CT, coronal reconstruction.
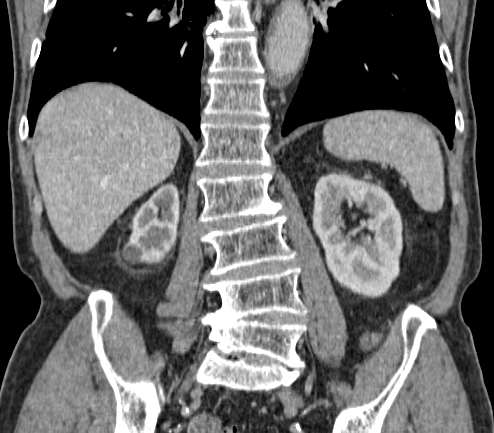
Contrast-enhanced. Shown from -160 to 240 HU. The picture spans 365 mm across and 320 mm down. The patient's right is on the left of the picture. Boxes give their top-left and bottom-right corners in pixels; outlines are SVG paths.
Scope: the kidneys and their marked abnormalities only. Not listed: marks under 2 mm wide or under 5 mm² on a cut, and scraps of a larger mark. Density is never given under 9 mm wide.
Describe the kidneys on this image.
Right kidney tissue: outline M163 183H174L177 187L178 194L180 196V217L178 222V230L176 238L169 252L154 266H148L141 259L143 254L141 250L135 244L128 243L133 231L135 217L139 208L154 194Z. Left kidney tissue: outline M329 173H345L347 175H352L355 179H361L367 183H377L383 187L390 195L395 203L396 208L399 211L403 228V248L400 253L399 259V274L392 282L388 291L380 297H365L359 293L354 292L351 289L346 288L333 276V274L330 272V269L327 266L325 249L314 229V207L316 183L322 175H327Z.
- 16 x 14 mm abnormality of the right kidney, lateral part, at x1=121 y1=243 x2=144 y2=265; average density 15 HU, near water density.
No abnormality is recorded in the left kidney on this cut.